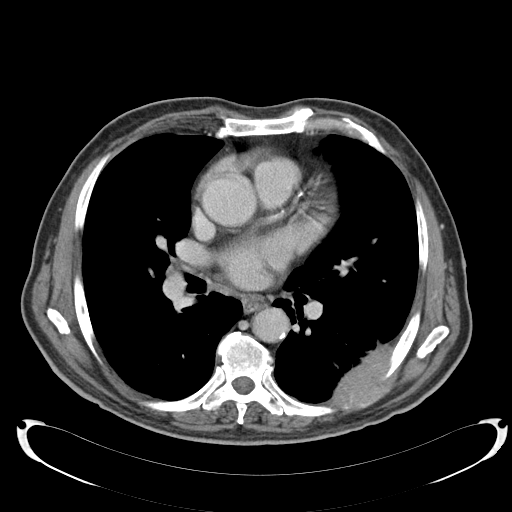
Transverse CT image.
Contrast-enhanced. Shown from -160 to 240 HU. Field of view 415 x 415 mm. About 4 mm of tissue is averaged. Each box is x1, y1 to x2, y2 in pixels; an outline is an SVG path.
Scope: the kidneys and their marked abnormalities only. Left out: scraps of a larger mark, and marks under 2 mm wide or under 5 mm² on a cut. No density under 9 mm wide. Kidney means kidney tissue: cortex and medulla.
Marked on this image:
No kidney is on this slice, which lies about 17 cm above the level of the kidneys.